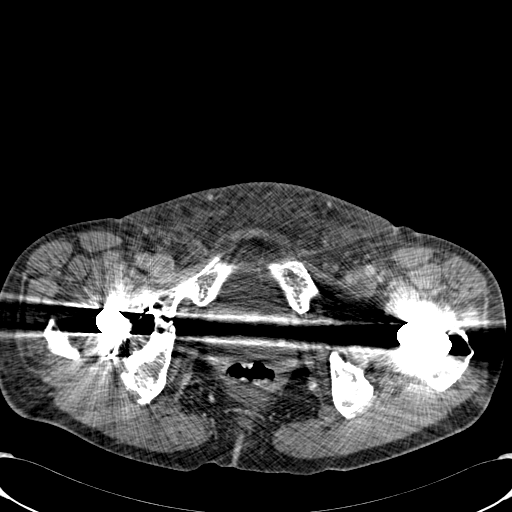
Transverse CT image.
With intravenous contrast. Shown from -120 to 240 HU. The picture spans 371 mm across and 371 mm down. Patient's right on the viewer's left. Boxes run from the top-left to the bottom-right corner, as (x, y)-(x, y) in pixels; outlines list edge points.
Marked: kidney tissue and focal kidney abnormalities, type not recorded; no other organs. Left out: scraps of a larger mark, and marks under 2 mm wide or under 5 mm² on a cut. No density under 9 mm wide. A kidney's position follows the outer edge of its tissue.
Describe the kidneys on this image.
No kidney is on this slice, which lies roughly 17 cm below the level of the kidneys.